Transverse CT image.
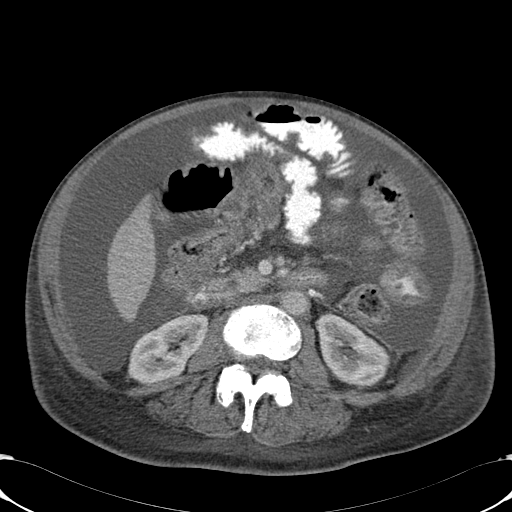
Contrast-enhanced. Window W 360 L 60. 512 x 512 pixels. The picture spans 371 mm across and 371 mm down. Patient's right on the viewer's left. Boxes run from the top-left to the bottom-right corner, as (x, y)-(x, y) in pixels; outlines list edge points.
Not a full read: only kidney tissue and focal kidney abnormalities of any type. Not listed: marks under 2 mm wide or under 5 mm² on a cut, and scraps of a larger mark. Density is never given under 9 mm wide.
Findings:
Right kidney tissue: (126, 313)-(210, 388). Left kidney tissue: (317, 312)-(390, 388); the slice crosses its lower pole.
No abnormality is recorded in either kidney on this cut.